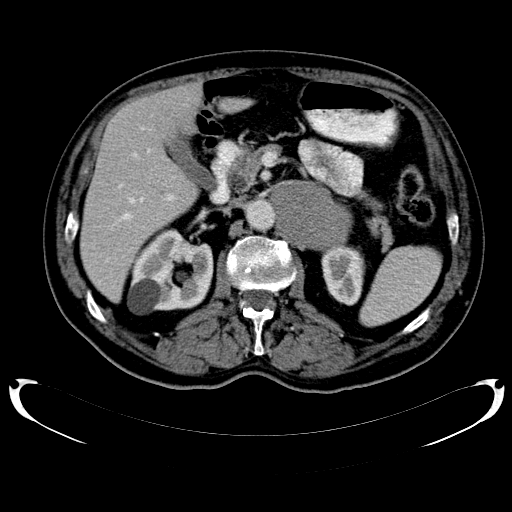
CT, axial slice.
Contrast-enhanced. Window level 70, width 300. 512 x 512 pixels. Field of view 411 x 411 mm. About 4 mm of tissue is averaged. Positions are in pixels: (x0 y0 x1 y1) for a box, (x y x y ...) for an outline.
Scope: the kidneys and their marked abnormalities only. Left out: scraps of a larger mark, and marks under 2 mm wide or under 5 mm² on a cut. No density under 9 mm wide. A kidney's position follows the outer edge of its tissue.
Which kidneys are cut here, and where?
Right kidney tissue: outline (167 230 176 231 188 244 209 245 212 252 213 274 207 295 203 301 198 305 187 309 152 311 160 300 162 294 162 289 160 286 149 278 142 280 133 287 130 286 130 282 133 277 134 266 139 256 149 244 162 232). Left kidney tissue: outline (339 247 355 248 359 252 360 256 364 261 364 279 362 283 360 299 356 304 352 306 341 304 334 299 327 288 323 276 323 269 321 264 323 256 329 251), cut through its upper pole.
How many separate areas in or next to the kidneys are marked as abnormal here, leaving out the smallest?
One.
The right kidney has a focal lesion of 3.1 x 2.6 cm, posterolateral part, at (127 277 163 315); about 10 HU inside, close to water in density.
No focal lesion is recorded in the left kidney on this cut.